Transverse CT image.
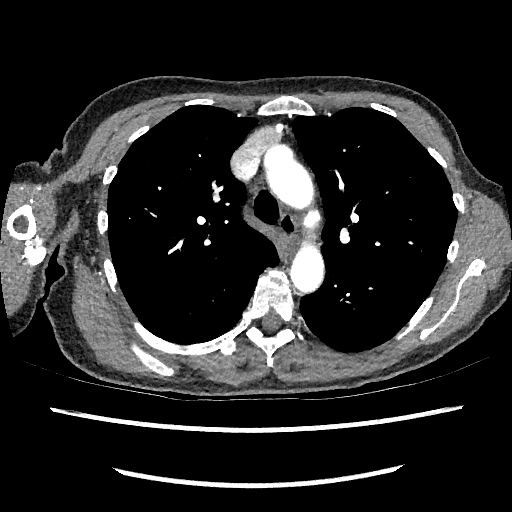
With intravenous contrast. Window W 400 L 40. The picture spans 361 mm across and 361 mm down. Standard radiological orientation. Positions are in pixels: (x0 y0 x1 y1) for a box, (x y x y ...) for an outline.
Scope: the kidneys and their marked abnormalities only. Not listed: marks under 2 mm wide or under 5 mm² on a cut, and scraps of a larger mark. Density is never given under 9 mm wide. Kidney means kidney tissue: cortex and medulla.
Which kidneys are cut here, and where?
This slice is about 14 cm above the level of the kidneys and shows no kidney.
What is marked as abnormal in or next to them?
None.